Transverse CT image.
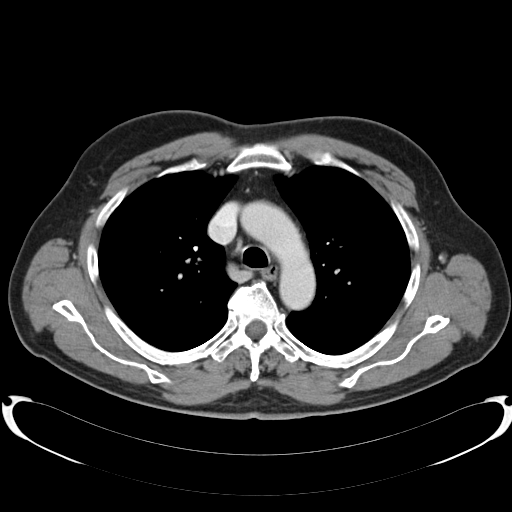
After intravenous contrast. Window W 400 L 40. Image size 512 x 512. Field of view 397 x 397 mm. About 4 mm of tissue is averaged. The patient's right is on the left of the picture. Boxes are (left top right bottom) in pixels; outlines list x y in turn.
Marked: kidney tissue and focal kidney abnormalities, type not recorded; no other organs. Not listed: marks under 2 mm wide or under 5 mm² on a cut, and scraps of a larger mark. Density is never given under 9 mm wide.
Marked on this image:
This slice is about 21 cm above the level of the kidneys and shows no kidney.